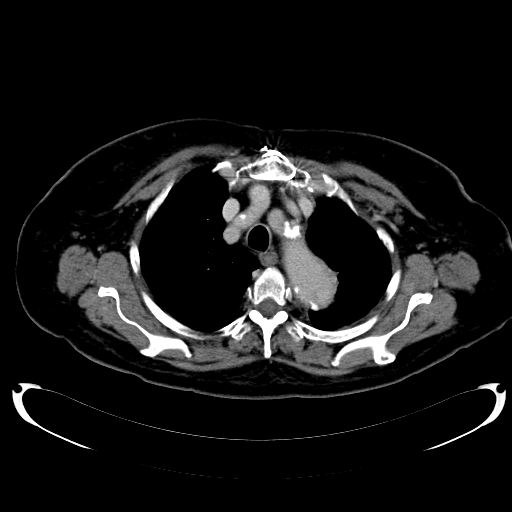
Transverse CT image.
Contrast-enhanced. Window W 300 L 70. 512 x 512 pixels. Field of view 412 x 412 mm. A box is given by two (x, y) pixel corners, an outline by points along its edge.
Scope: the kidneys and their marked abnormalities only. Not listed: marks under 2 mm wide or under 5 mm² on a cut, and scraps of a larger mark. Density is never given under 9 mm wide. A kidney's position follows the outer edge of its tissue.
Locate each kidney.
No kidney is on this slice, which lies roughly 21 cm above the level of the kidneys.
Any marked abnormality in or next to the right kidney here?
No.
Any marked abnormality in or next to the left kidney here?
No.